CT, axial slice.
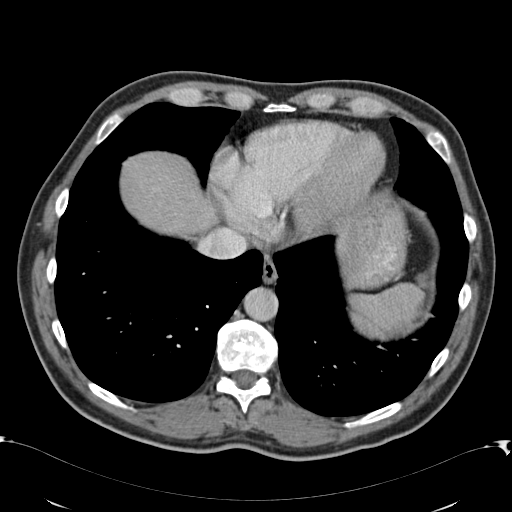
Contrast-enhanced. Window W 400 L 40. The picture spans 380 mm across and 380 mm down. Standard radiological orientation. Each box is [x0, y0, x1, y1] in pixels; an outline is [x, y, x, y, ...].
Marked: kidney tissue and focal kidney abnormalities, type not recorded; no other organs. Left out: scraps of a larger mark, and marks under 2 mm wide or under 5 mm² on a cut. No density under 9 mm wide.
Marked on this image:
This slice is roughly 3 cm above the level of the kidneys and shows no kidney.